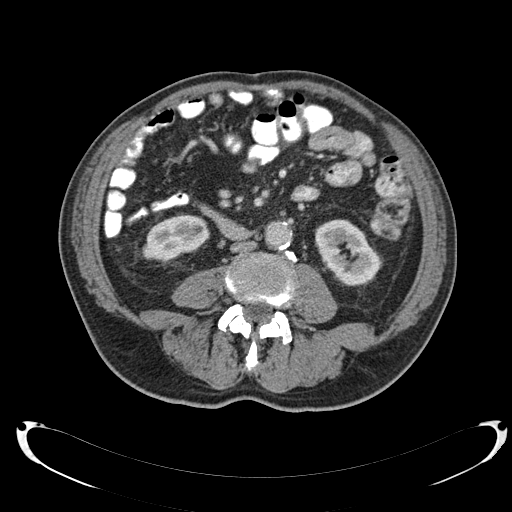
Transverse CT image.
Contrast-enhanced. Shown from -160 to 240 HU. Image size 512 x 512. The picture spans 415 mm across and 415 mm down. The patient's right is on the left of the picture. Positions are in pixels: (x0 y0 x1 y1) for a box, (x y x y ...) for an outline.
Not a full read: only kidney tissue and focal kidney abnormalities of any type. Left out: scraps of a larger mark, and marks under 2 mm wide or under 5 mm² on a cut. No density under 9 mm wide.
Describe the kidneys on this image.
Right kidney (141 214 212 263), cut through its lower pole. Left kidney (314 218 383 288); the slice crosses its lower pole.
6 x 5 mm focal abnormality of the right kidney, medial part, at (194 226 204 234). Focal abnormality of the left kidney, posterior part, 6 x 4 mm, at (343 265 353 272).
Summary: two marked focal abnormalities.